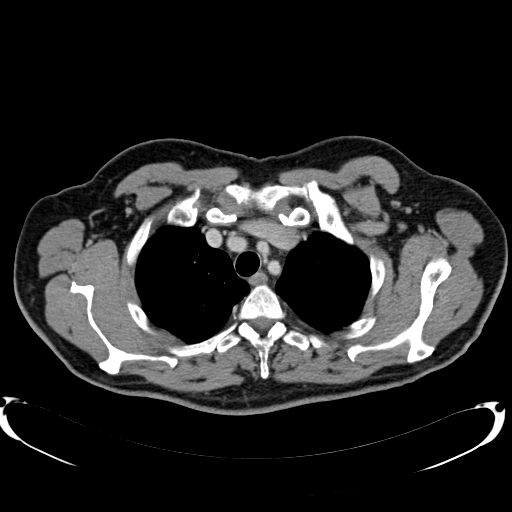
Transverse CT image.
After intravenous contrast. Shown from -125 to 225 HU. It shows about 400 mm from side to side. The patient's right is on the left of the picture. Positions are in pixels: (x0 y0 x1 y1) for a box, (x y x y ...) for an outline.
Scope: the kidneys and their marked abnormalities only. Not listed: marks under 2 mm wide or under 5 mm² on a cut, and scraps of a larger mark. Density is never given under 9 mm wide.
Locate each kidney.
No kidney is on this slice, which lies about 20 cm above the level of the kidneys.
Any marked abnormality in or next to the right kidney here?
No.
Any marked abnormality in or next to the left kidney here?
No.